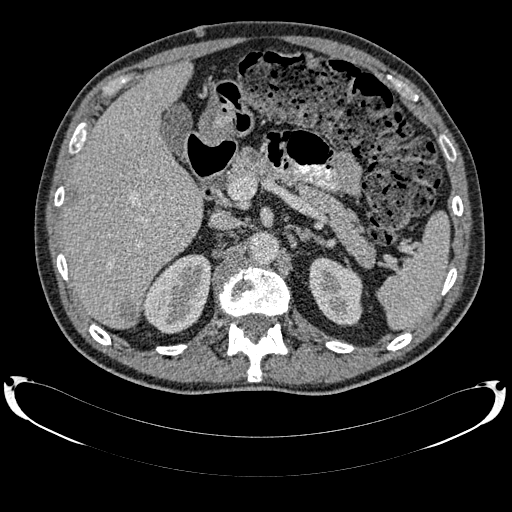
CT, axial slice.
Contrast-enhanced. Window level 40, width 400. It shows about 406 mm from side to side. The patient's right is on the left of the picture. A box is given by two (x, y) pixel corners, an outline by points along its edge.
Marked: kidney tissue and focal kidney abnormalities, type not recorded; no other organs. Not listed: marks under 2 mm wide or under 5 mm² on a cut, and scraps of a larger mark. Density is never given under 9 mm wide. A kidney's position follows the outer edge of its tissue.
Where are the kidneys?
Right kidney tissue: (144, 254)-(213, 335), cut through its upper pole. Left kidney tissue: (308, 256)-(363, 326), cut through its upper pole.
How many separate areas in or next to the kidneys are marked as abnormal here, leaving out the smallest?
None.
No focal abnormality is marked in either kidney on this image.